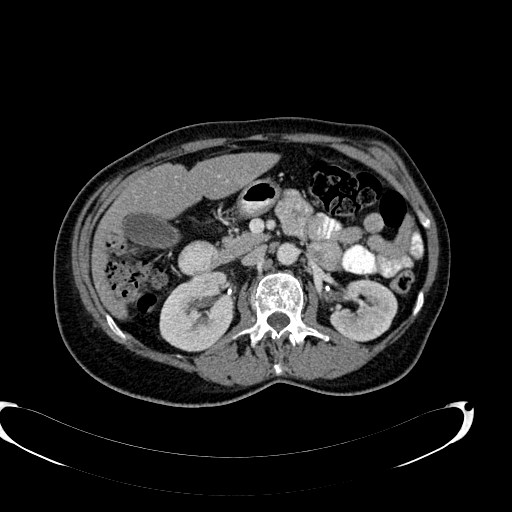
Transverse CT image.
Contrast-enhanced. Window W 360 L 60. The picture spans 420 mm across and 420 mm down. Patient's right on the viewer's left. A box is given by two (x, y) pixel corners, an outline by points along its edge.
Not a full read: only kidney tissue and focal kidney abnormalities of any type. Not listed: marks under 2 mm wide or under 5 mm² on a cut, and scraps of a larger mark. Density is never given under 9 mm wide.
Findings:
Right kidney tissue: outline (212, 272) (223, 273) (225, 276) (224, 285) (219, 289) (209, 290) (199, 295) (191, 302) (189, 306) (191, 309) (196, 308) (198, 310) (200, 318) (202, 320) (220, 298) (227, 297) (230, 298) (232, 301) (232, 320) (219, 339) (207, 348) (201, 351) (188, 351) (181, 349) (168, 342) (161, 335) (160, 318) (162, 309) (168, 297) (178, 286) (196, 278) (197, 276) (201, 276) (202, 273), cut through its mid portion. Left kidney tissue: outline (363, 279) (372, 280) (373, 282) (382, 284) (386, 288) (388, 288) (396, 297) (398, 310) (393, 319) (393, 322) (391, 323) (389, 329) (385, 333) (380, 335) (378, 338) (372, 340) (356, 341) (350, 339) (348, 336) (341, 334) (338, 330) (336, 330) (330, 323) (329, 318) (335, 312) (351, 312) (348, 313) (356, 316) (363, 313) (361, 312) (364, 312) (361, 311) (361, 307) (365, 307) (371, 304) (371, 302) (364, 295) (352, 298) (347, 296) (346, 293) (347, 284), at the level of its mid portion.
No focal abnormality is marked in either kidney on this image.